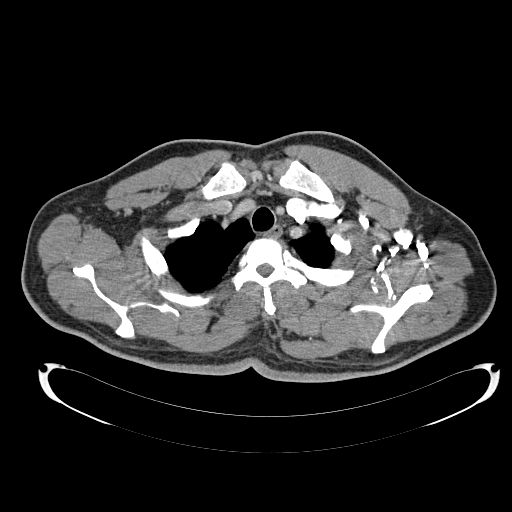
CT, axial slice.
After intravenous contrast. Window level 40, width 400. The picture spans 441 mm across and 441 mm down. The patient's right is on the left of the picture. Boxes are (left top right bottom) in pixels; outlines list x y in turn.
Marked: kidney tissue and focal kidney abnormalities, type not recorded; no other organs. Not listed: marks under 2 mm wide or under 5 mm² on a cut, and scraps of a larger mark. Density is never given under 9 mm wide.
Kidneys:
This slice is roughly 22 cm above the level of the kidneys and shows no kidney.